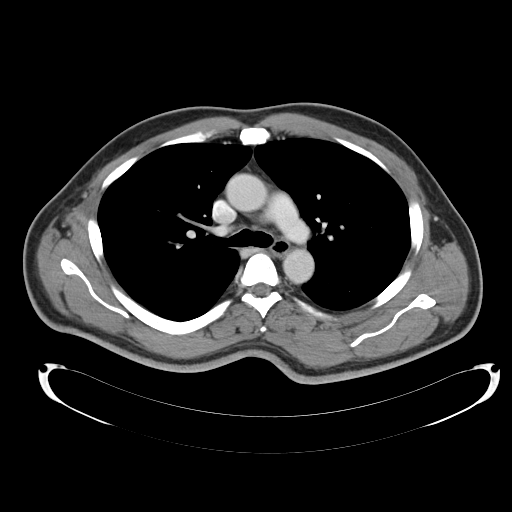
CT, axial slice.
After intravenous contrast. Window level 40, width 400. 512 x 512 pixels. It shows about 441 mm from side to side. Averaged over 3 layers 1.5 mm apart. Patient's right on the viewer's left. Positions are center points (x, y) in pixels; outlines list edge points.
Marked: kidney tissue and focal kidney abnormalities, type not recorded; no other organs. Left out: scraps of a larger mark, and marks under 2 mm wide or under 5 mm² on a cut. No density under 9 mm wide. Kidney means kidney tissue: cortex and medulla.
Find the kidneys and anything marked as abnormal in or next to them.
This slice is roughly 15 cm above the level of the kidneys and shows no kidney.